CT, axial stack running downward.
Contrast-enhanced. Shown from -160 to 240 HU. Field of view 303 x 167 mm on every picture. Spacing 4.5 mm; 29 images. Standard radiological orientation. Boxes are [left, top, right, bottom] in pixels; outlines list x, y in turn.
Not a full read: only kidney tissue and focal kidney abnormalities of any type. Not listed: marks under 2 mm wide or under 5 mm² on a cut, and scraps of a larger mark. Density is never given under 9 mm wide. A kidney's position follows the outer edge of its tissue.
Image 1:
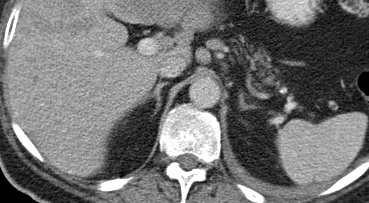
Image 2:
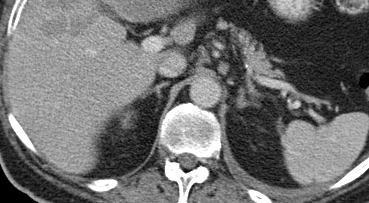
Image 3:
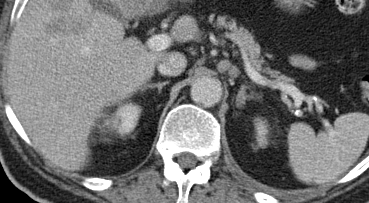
Right kidney: first seen on image 2. Left kidney: first seen on image 3. Image 2: right kidney [119, 109, 136, 129]. The right kidney shows a focal abnormality that goes on past image 3.
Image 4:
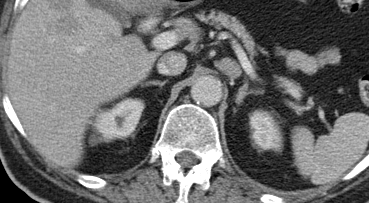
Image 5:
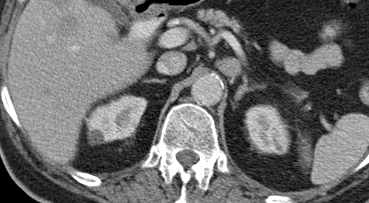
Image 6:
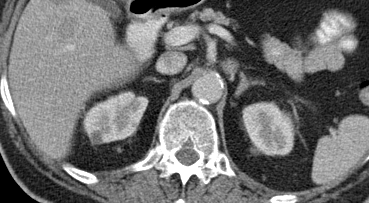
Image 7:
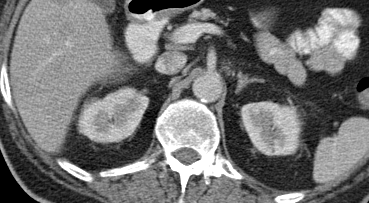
Image 6: right kidney outline [126, 92, 131, 92, 137, 96, 143, 96, 148, 100, 145, 112, 134, 133, 128, 136, 127, 138, 117, 139, 104, 143, 103, 135, 98, 131, 94, 132, 91, 135, 91, 137, 88, 137, 84, 130, 84, 122, 86, 115, 91, 109, 99, 103, 105, 102, 110, 98] and left kidney [241, 100, 296, 158]. 6 mm focal abnormality of the left kidney, medial upper third, seen on image 4, [248, 127, 255, 136]. 5 mm focal abnormality of the left kidney, posterolateral upper third, seen on image 5, [275, 145, 283, 152]. 9 mm focal abnormality of the right kidney, upper third, on images 3 to 5, widest on image 4 at [114, 115, 125, 128]. 14 mm focal abnormality of the right kidney, posterolateral upper third, seen from image 3 to 6; on image 5 it is at [87, 128, 105, 147]; attenuation near 10 HU, near water density. Left renal focal abnormality, on image 7 at [271, 148, 276, 154]; under 5 mm on this cut.
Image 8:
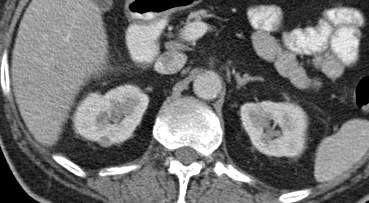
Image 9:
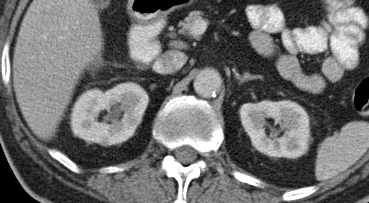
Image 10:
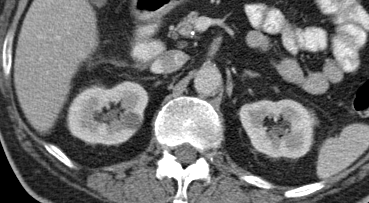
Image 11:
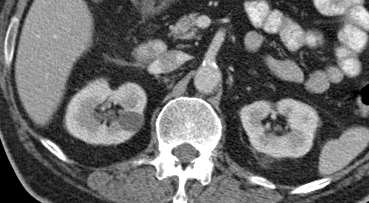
Image 11: right kidney outline [96, 80, 105, 80, 108, 84, 108, 87, 112, 90, 115, 90, 119, 86, 126, 83, 135, 83, 145, 91, 146, 106, 143, 113, 136, 111, 124, 111, 121, 104, 115, 101, 111, 101, 107, 105, 100, 106, 96, 109, 94, 113, 94, 117, 97, 121, 107, 126, 113, 123, 118, 123, 119, 126, 124, 130, 134, 132, 132, 137, 127, 141, 119, 143, 117, 145, 88, 144, 86, 141, 76, 138, 67, 129, 66, 114, 69, 102, 80, 90, 86, 88, 89, 84, 95, 82] and left kidney [238, 97, 320, 160]. Focal abnormality of the right kidney, posterior upper third, 11 mm, on images 8 to 9, widest on image 8 at [97, 135, 112, 148]. Another focal abnormality on the right continues beyond image 11. A focal abnormality on the left continues beyond image 11.
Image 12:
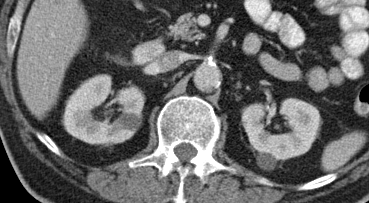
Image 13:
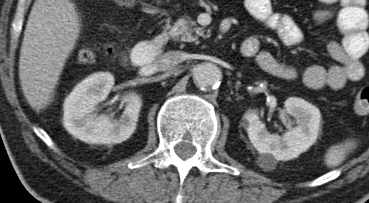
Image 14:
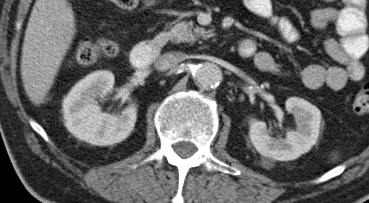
On image 14, right kidney [60, 68, 139, 148] and left kidney outline [295, 96, 312, 103, 321, 111, 321, 134, 319, 135, 316, 145, 314, 145, 304, 155, 298, 157, 296, 160, 275, 162, 269, 156, 261, 156, 260, 153, 252, 145, 249, 136, 249, 119, 254, 117, 259, 121, 265, 123, 268, 132, 274, 138, 277, 138, 279, 136, 280, 138, 284, 138, 289, 130, 293, 130, 296, 128, 294, 115, 285, 110, 285, 101, 289, 97]. 22 mm focal abnormality of the right kidney, medial part, at the junction of the middle third and upper third, on images 10 to 13, widest on image 11 at outline [122, 111, 137, 111, 144, 115, 144, 124, 138, 132, 125, 131, 119, 127, 117, 121, 119, 117, 119, 114]; attenuation near 10 HU, near water density, darker than the nearby kidney tissue (about 95 HU). Focal abnormality of the left kidney, medial part, at the junction of the middle third and upper third, 9 mm, seen on image 13, [238, 117, 251, 129]. Focal abnormality of the left kidney, posteromedial part, at the junction of the middle third and upper third, 19 mm, seen from image 11 to 14; on image 13 it is at outline [262, 152, 271, 152, 277, 156, 278, 164, 274, 171, 266, 172, 255, 164, 258, 154]; average density 15 HU, hypodense to the adjacent parenchyma (125 HU).
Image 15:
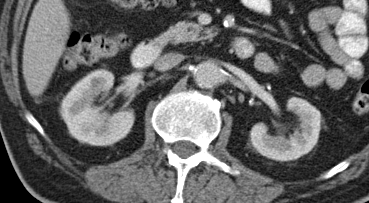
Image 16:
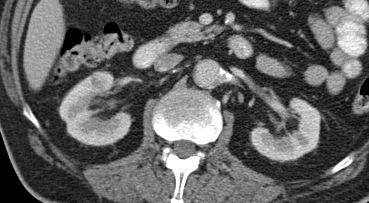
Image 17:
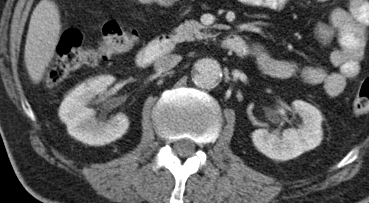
Image 15: right kidney [59, 67, 136, 148] and left kidney [248, 95, 324, 163]. The right kidney has a focal abnormality of 6 mm, anterior middle third, seen from image 15 to 16; on image 16 it is at [93, 77, 100, 85].
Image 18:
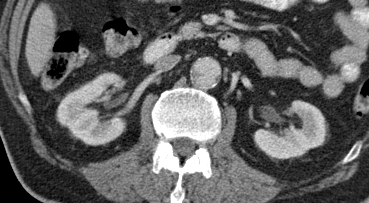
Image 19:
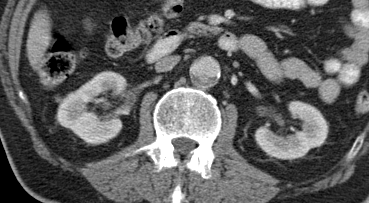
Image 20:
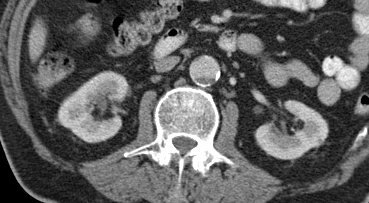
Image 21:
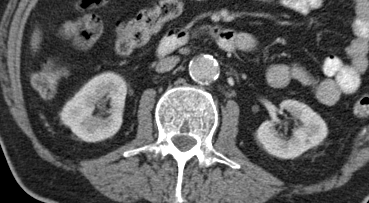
On image 18, right kidney [55, 71, 128, 147] and left kidney [252, 98, 327, 162]. The left kidney has a focal abnormality of 6 mm, lateral lower third, on image 20 at [316, 137, 325, 146]. Another focal abnormality on the left continues beyond image 21.
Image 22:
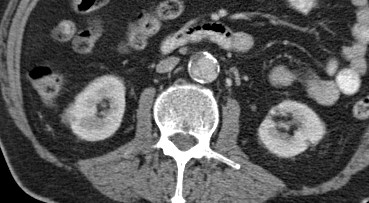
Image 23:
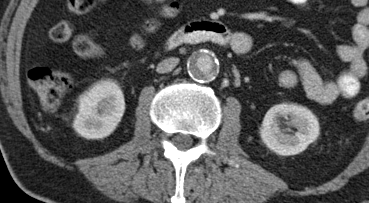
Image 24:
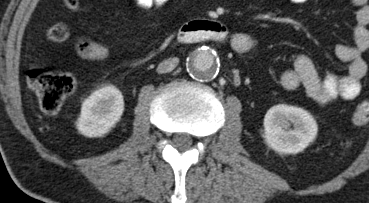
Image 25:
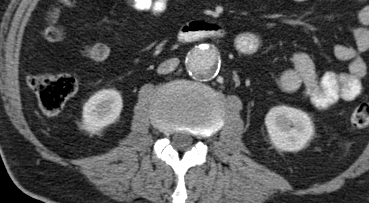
Image 25: right kidney [81, 87, 124, 136] and left kidney [264, 104, 316, 153]. Focal abnormality of the left kidney, posterolateral lower third, 6 mm, seen from image 21 to 22; on image 22 it is at [304, 139, 313, 146].
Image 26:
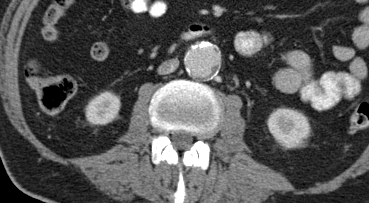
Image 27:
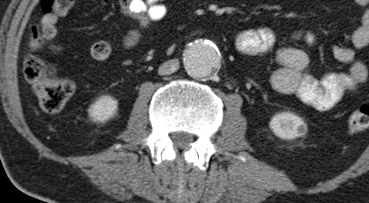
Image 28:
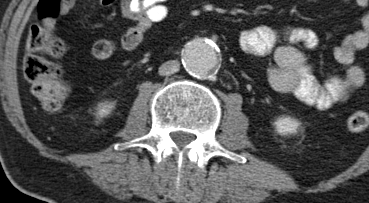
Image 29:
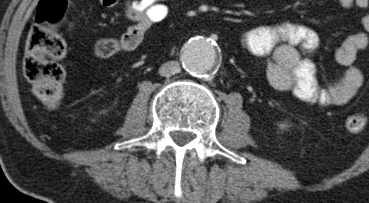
On image 27, right kidney [87, 93, 119, 124] and left kidney outline [279, 112, 295, 113, 297, 116, 304, 119, 306, 125, 302, 124, 299, 125, 296, 128, 297, 132, 299, 134, 304, 134, 304, 136, 293, 140, 284, 140, 275, 135, 271, 128, 271, 121, 274, 114]. The left kidney has a focal abnormality of 9 mm, lateral lower third, on images 27 to 28, widest on image 27 at [295, 123, 307, 135]. The left kidney ends on image 28. The right kidney ends on image 28.
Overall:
Right kidney: about 12.5 cm long, about 180 mL of kidney tissue, five marked focal abnormalities seen on these images.
Left kidney: about 12 cm long, about 170 mL of kidney tissue, eight marked focal abnormalities.